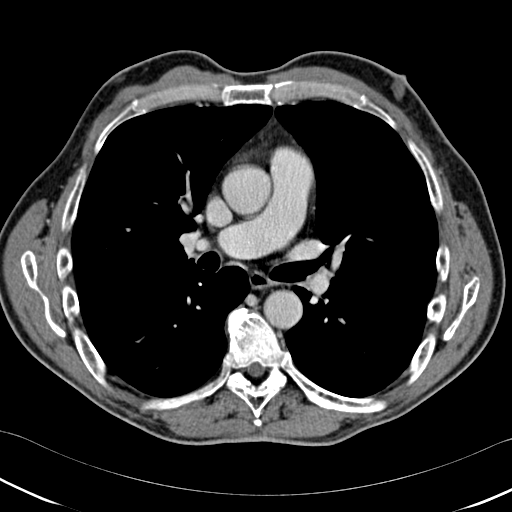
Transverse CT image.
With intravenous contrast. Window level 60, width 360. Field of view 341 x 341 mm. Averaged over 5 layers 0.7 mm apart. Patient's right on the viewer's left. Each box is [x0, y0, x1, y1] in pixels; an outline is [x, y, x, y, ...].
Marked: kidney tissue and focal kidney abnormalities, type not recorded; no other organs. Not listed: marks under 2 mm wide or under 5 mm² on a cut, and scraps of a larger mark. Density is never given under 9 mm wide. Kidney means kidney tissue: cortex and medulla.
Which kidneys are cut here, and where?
This slice is roughly 13 cm above the level of the kidneys and shows no kidney.
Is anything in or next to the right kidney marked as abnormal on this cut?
No.
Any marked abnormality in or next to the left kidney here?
No.